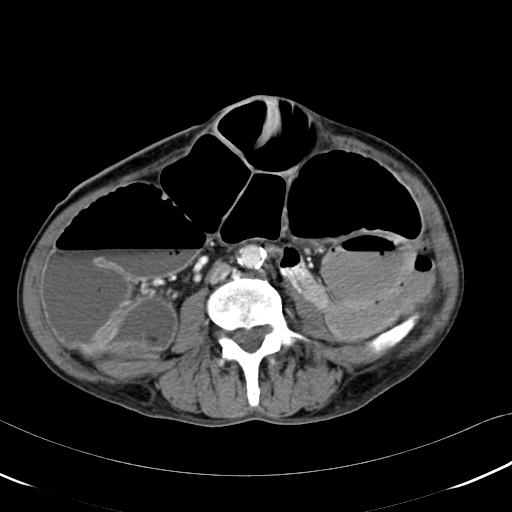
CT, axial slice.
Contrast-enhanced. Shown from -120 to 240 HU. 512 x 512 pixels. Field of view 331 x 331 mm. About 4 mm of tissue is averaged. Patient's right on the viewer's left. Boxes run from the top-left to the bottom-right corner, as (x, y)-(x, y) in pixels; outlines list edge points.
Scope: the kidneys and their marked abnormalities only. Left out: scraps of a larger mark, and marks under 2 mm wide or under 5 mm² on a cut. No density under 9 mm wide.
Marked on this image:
The slice lies below the level of the kidneys, by roughly 4 cm; no kidney tissue is cut.